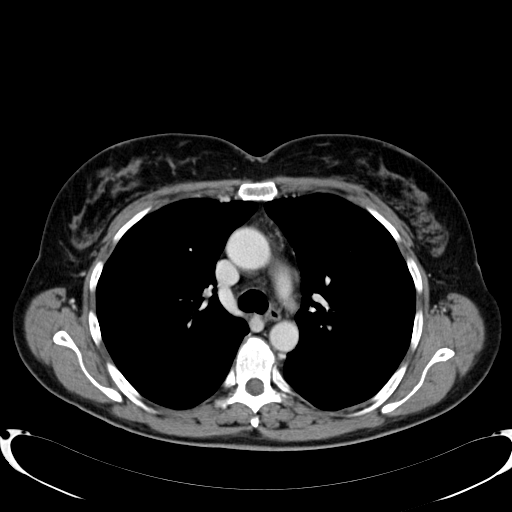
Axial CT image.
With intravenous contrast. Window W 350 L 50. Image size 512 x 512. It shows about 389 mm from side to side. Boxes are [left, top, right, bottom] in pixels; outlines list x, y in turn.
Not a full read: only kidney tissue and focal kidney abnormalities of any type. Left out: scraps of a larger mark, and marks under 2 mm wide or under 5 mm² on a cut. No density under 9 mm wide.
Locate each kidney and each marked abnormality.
The slice lies above the level of the kidneys, by about 16 cm; no kidney tissue is cut.